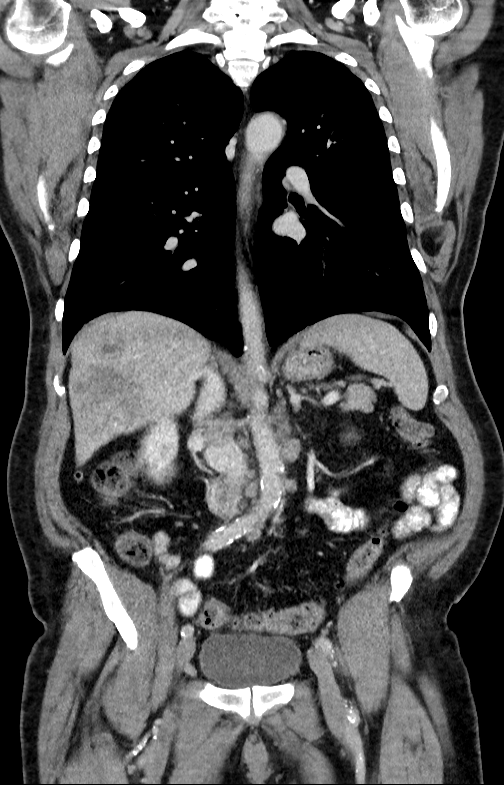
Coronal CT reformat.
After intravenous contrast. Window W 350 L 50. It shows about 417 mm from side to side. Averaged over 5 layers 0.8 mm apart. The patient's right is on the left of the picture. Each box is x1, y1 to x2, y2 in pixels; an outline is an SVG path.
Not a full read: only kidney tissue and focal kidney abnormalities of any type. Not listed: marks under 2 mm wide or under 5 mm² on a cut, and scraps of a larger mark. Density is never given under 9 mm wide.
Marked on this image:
Right kidney tissue: outline M167 418L172 419L176 431L177 452L172 463L171 474L166 475L163 478H154L149 475L146 462L142 457V447L145 438V433L147 428Z. No left kidney on this image.
No focal abnormality is recorded in the right kidney on this cut.